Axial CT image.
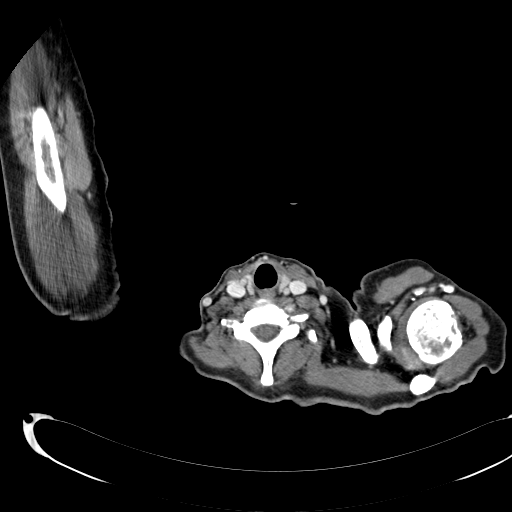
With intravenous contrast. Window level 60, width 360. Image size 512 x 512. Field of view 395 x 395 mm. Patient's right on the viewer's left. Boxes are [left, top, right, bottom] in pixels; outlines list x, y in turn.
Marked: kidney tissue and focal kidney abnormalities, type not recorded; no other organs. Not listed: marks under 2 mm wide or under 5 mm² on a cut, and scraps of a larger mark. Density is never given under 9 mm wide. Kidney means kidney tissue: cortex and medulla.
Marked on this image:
This slice is about 24 cm above the level of the kidneys and shows no kidney.